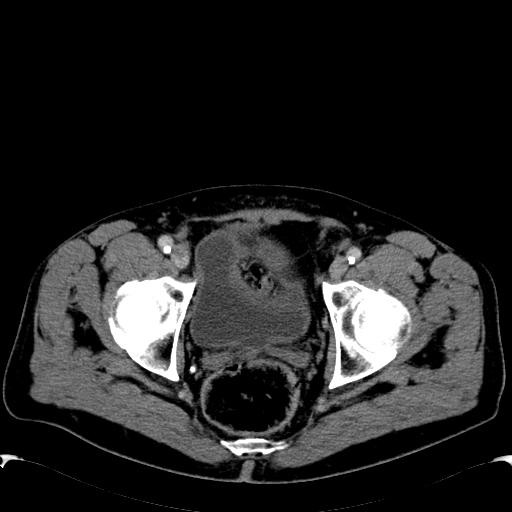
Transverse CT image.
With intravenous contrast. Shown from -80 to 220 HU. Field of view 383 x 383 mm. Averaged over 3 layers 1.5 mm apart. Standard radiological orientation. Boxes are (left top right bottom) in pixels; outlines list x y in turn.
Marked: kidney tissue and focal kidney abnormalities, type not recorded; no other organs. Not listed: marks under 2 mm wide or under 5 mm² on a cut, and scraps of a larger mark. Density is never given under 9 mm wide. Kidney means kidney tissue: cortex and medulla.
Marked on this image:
No kidney is on this slice, which lies roughly 16 cm below the level of the kidneys.